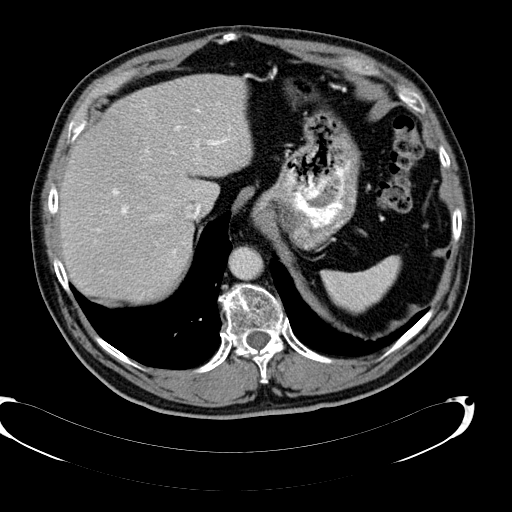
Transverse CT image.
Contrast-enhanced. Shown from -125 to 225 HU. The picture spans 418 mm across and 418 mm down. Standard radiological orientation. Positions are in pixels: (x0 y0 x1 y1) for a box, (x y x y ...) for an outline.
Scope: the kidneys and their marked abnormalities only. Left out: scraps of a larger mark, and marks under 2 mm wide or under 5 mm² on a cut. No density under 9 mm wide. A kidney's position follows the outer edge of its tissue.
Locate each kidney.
This slice is about 4 cm above the level of the kidneys and shows no kidney.
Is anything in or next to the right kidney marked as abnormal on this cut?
No.
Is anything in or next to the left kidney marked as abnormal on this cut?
No.